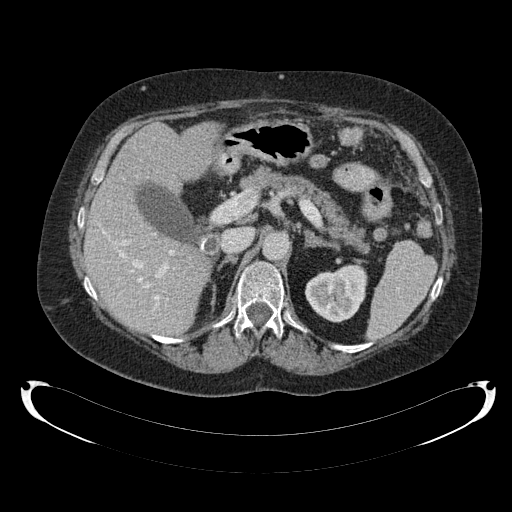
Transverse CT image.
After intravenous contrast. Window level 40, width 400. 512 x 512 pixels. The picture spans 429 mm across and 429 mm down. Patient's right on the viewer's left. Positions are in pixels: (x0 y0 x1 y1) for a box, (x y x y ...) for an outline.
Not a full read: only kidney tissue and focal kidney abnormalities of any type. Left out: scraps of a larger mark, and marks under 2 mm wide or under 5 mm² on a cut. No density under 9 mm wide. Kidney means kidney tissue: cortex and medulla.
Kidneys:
No right kidney on this image. The left renal parenchyma is at (304 263 370 324), at the level of its upper pole.
No abnormality is recorded in the left kidney on this cut.